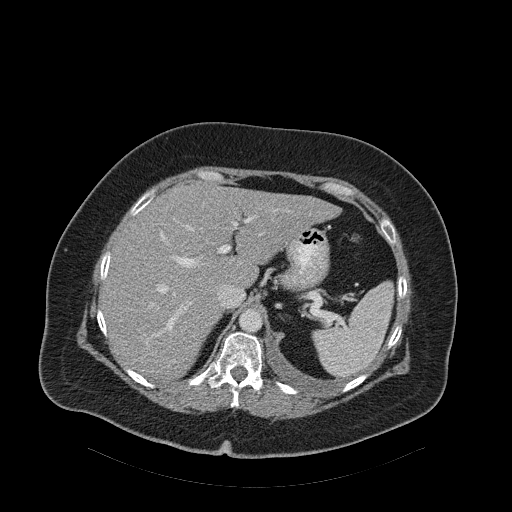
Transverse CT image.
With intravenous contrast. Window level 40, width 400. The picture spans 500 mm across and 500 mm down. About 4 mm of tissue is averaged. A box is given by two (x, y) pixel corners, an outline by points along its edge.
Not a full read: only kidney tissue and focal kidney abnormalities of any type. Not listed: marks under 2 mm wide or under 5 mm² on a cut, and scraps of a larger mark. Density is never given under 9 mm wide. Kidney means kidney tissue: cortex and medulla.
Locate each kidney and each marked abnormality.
This slice is less than 3 cm above the level of the kidneys and shows no kidney.